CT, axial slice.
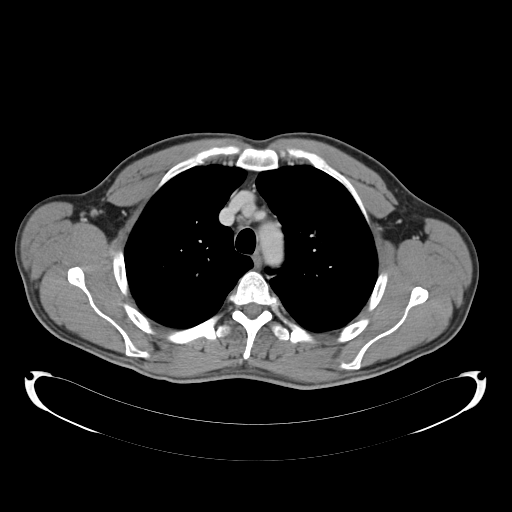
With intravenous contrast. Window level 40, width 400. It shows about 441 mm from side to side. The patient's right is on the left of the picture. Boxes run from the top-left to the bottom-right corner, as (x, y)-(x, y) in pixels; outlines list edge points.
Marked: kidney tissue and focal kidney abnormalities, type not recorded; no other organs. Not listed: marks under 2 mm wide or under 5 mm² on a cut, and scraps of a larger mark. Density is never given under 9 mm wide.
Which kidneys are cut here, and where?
This slice is roughly 23 cm above the level of the kidneys and shows no kidney.
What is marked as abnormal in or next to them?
None.